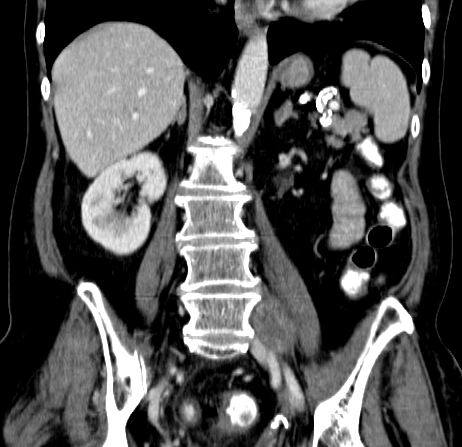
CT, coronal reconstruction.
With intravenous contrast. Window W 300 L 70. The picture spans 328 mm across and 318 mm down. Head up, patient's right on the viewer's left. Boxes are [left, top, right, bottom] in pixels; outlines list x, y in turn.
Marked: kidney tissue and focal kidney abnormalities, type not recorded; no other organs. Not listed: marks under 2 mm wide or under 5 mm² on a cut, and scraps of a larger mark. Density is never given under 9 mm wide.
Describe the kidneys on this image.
Right kidney [80, 152, 169, 257]. The left kidney is not seen on this cut.
The right kidney shows no marked abnormality here.